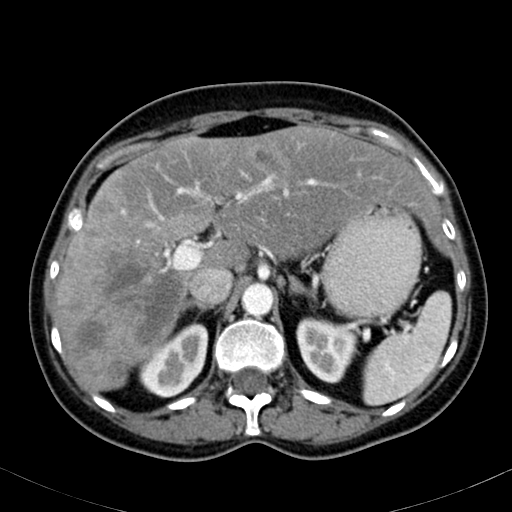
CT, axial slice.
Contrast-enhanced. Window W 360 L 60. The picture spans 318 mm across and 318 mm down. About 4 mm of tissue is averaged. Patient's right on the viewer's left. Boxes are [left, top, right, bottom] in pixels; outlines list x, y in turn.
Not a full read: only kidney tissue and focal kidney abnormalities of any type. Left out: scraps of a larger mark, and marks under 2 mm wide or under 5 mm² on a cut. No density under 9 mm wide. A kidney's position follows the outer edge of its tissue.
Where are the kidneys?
The right renal parenchyma is at [138, 322, 210, 399], cut through its upper pole. The left renal parenchyma is at [296, 317, 355, 385], at the level of its upper pole.
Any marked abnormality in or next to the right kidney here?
No. No abnormality is recorded in the right kidney on this cut.
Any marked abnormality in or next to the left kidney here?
No. No focal abnormality is marked in the left kidney on this image.